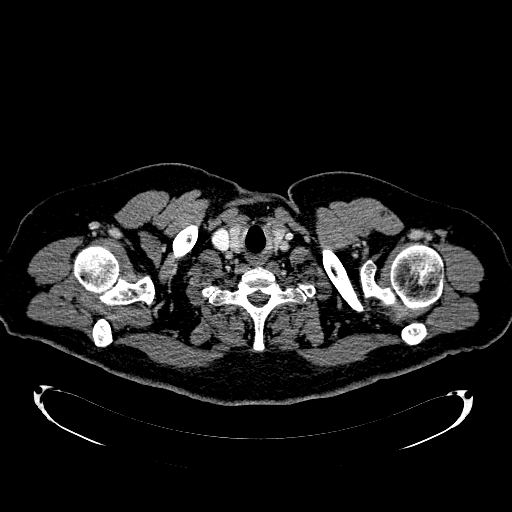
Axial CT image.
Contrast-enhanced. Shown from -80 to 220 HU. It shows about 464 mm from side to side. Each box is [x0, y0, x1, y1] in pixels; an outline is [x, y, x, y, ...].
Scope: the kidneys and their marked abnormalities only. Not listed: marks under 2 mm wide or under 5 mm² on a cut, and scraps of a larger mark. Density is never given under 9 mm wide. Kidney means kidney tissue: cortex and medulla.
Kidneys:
No kidney is on this slice, which lies roughly 29 cm above the level of the kidneys.